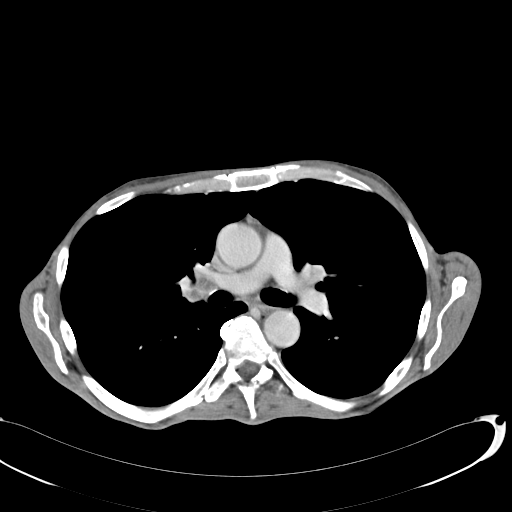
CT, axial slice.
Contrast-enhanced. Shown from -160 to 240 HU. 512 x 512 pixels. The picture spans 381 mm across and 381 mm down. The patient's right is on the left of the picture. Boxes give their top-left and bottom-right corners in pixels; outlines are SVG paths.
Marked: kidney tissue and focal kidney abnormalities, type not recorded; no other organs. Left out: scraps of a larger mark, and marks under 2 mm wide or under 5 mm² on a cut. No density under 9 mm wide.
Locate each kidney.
This slice is roughly 21 cm above the level of the kidney and shows no kidney.
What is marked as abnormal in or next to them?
None.